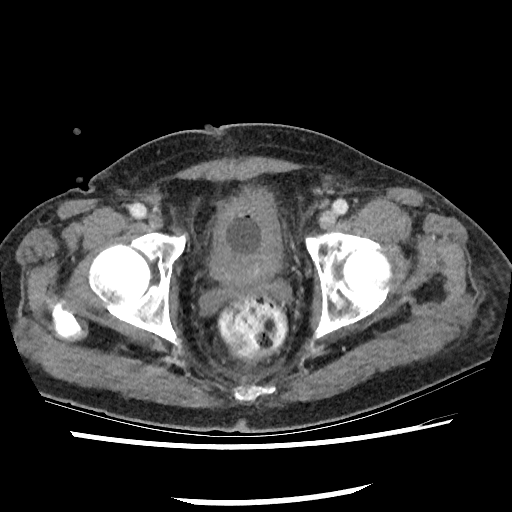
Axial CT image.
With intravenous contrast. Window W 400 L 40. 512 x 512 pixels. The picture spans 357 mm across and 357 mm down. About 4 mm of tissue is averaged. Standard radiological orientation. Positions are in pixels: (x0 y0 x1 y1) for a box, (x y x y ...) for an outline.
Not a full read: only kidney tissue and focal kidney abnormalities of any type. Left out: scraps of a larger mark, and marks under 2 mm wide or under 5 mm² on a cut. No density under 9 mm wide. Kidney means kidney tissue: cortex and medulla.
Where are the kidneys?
The slice lies below the level of the kidneys, by about 10 cm; no kidney tissue is cut.
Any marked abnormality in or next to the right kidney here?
No.
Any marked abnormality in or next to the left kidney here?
No.